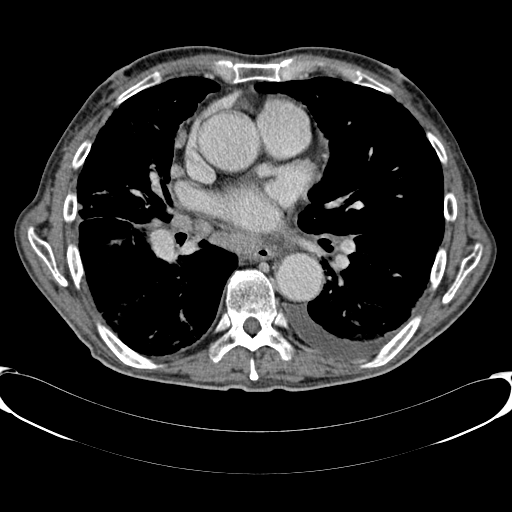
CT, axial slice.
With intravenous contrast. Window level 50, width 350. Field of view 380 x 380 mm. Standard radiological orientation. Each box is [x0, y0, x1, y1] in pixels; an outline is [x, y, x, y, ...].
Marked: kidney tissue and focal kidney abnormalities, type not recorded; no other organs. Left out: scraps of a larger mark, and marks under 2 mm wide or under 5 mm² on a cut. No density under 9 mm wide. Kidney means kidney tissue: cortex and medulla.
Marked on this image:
This slice is about 12 cm above the level of the kidneys and shows no kidney.